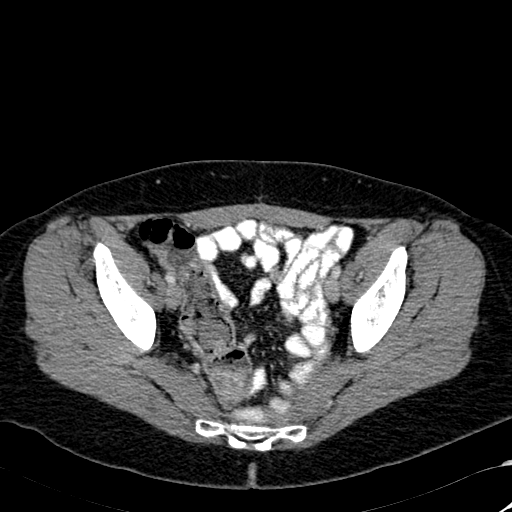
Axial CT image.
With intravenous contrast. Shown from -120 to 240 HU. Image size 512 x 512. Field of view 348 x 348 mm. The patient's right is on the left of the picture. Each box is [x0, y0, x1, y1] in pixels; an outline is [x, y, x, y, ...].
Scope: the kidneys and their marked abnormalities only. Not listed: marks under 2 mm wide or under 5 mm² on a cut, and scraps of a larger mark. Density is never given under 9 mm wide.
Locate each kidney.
No kidney is on this slice, which lies about 9 cm below the level of the kidneys.
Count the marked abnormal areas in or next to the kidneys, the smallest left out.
None.